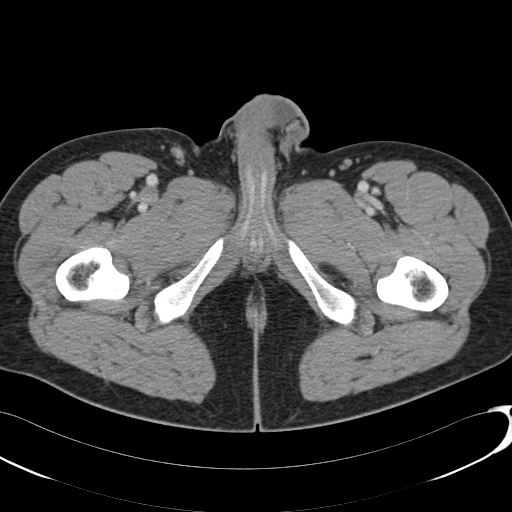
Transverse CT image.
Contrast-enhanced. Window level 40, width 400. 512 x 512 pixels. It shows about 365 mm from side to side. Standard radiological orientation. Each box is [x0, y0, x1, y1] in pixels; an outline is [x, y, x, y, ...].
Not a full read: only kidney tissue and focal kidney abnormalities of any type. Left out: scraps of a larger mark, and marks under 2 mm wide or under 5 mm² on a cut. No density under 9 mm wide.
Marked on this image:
No kidney is on this slice, which lies about 26 cm below the level of the kidneys.